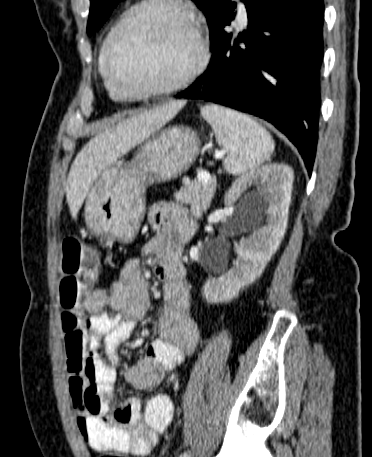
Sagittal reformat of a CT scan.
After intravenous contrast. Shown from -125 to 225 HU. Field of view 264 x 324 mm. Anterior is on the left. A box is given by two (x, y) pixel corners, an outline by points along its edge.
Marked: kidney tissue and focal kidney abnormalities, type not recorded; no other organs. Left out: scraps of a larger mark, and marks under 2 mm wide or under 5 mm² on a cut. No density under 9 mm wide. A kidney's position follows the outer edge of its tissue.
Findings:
Left kidney (200, 161)-(296, 306).
The left kidney shows no marked focal abnormality here.